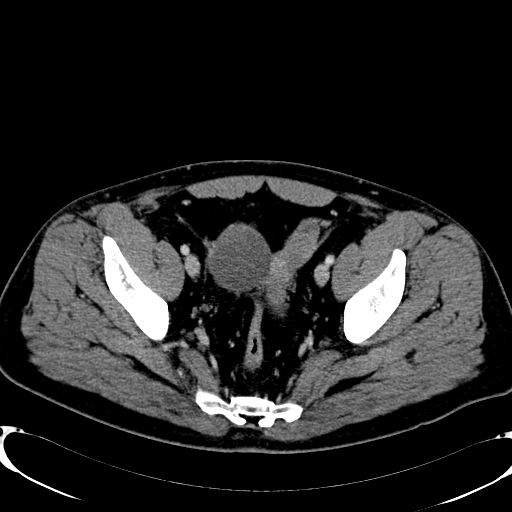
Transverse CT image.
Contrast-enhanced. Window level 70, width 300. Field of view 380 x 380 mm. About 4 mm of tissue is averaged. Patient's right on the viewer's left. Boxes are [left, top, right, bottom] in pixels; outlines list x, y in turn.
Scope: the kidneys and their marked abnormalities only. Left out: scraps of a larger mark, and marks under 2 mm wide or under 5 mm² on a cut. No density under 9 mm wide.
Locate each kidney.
This slice is about 17 cm below the level of the kidneys and shows no kidney.
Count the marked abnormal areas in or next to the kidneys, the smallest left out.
None.